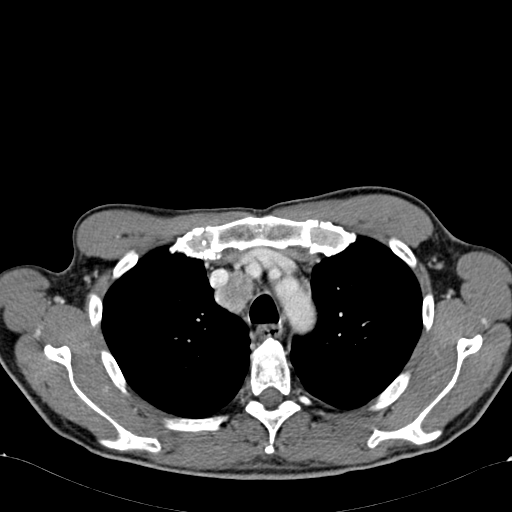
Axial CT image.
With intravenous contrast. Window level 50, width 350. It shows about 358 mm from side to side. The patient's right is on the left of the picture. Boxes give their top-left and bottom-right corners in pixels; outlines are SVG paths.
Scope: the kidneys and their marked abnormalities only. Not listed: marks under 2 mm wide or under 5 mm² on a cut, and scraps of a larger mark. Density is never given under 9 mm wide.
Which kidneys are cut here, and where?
The slice lies above the level of the kidney, by roughly 21 cm; no kidney tissue is cut.
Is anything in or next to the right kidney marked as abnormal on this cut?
No.
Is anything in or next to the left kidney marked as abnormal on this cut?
No.